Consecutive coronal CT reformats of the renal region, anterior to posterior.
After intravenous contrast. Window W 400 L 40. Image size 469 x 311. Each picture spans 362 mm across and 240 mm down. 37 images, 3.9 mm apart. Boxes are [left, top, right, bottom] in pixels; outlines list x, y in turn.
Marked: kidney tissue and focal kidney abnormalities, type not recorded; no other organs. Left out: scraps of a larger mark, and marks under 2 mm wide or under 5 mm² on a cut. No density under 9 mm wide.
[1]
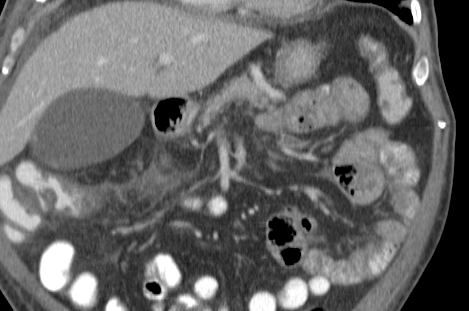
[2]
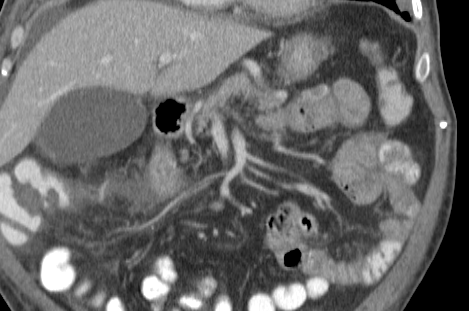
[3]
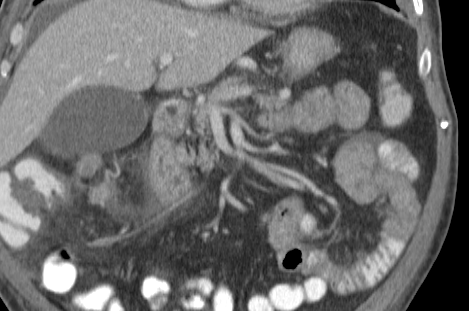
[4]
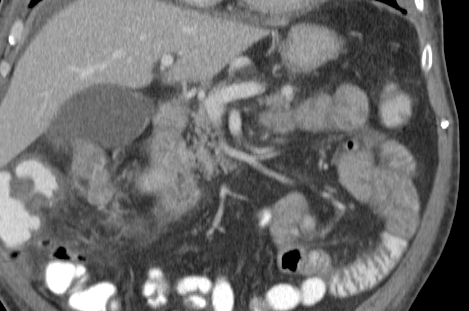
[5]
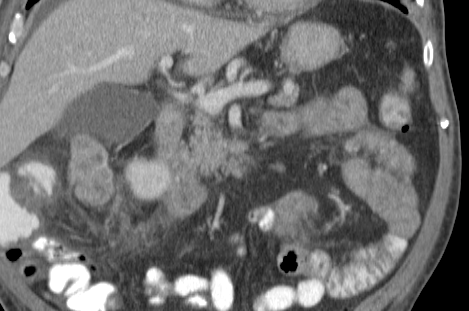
Right kidney: first seen on image 4. The right kidney shows a focal lesion that goes on past image 5.
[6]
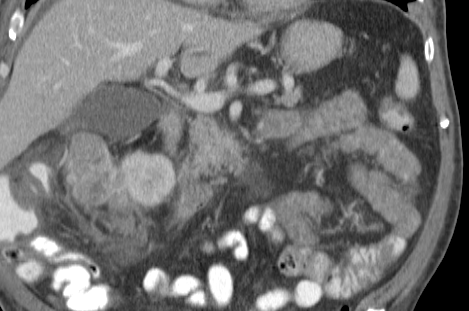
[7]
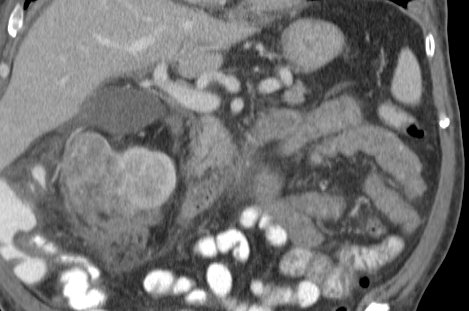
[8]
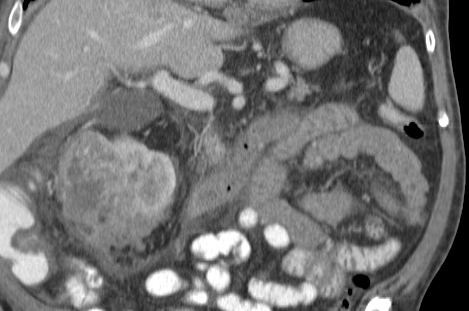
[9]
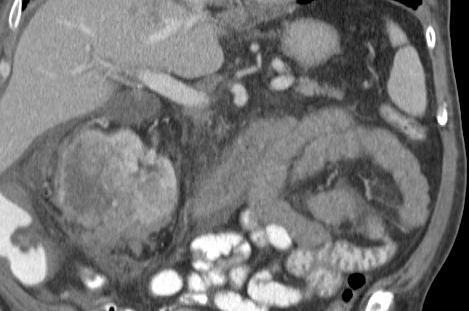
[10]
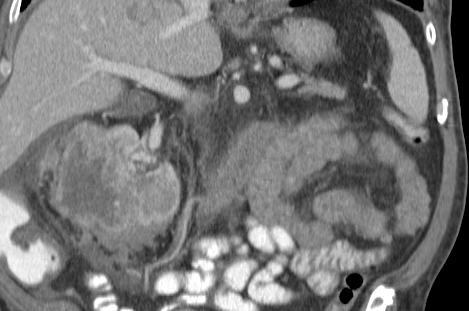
Image 9: right kidney outline [120, 130, 129, 130, 136, 134, 145, 146, 160, 153, 170, 160, 175, 169, 177, 183, 169, 177, 157, 173, 152, 173, 155, 169, 150, 164, 143, 163, 140, 165, 144, 168, 145, 173, 137, 173, 131, 171, 136, 166, 132, 163, 134, 160, 131, 156, 125, 152, 123, 145, 114, 142, 101, 134, 101, 131, 113, 133]. The right kidney shows a focal lesion that goes on past image 10.
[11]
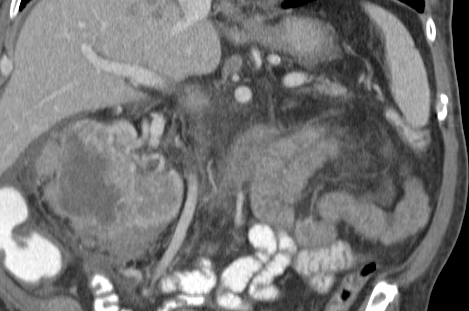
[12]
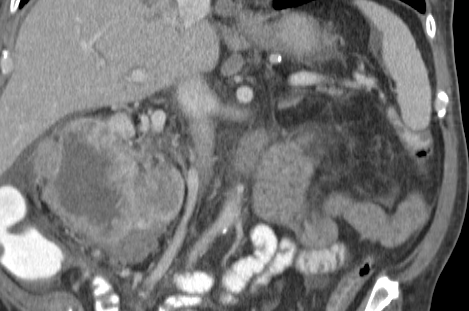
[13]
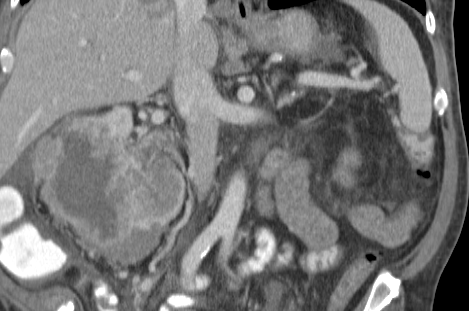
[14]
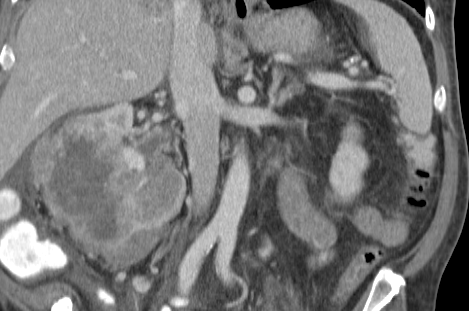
The left kidney comes into view on image 13. The right kidney shows a focal lesion that goes on past image 14.
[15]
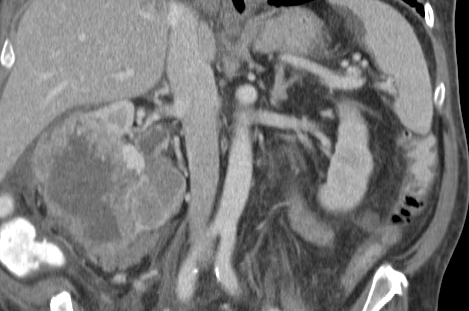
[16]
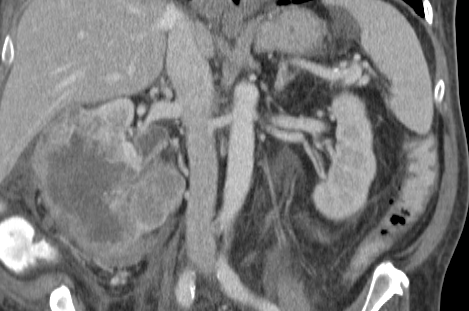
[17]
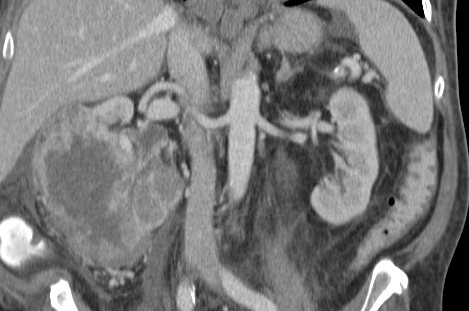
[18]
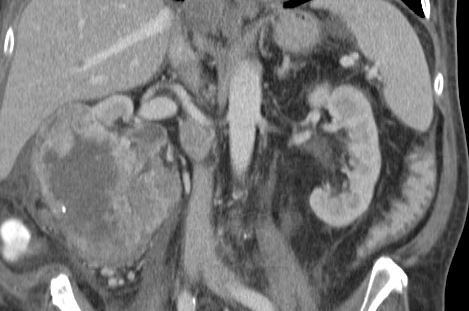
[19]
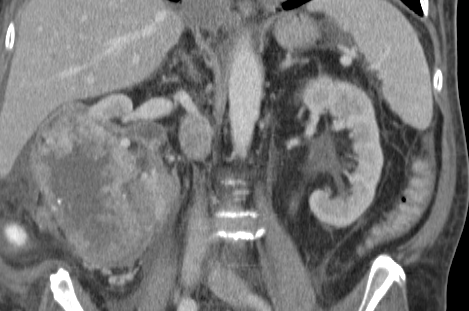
On image 17, right kidney outline [118, 95, 128, 96, 132, 101, 133, 114, 131, 119, 128, 122, 119, 121, 117, 123, 112, 124, 104, 117, 99, 117, 97, 115, 91, 114, 92, 110, 103, 102] and left kidney [309, 86, 381, 228]. A focal lesion on the right continues beyond image 19.
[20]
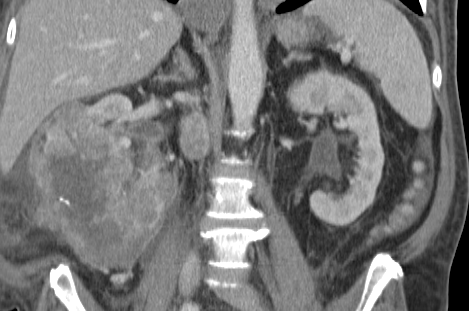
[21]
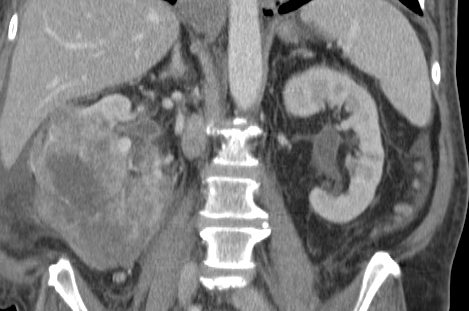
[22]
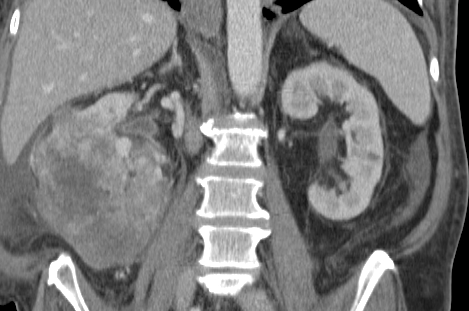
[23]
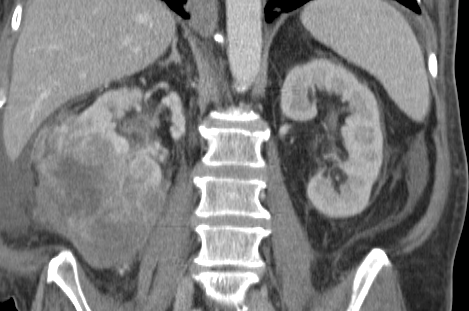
Image 22: left kidney [279, 60, 385, 222]. 6 mm focal lesion of the left kidney, lateral part, at the junction of the lower pole and mid portion, on image 22 at [368, 153, 378, 161]. The right kidney shows a focal lesion that goes on past image 23.
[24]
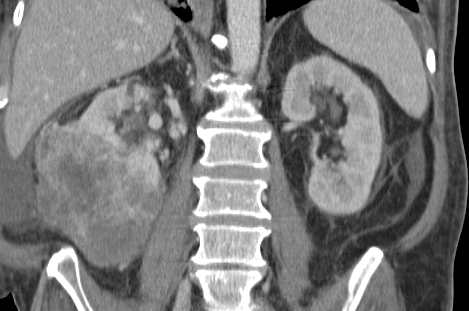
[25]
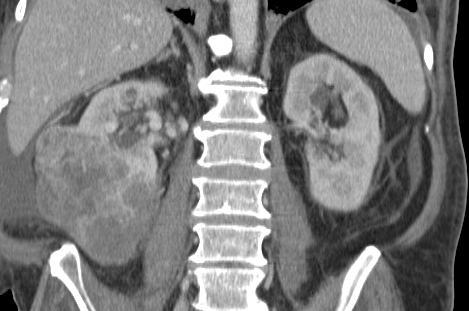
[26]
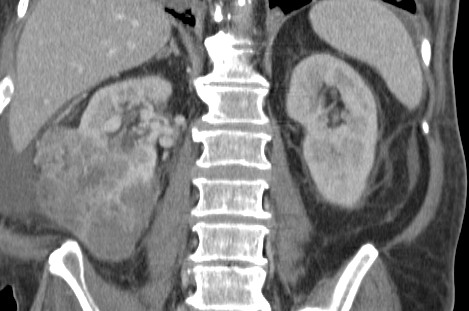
On image 26, left kidney [284, 50, 380, 210]. 11 mm focal lesion of the right kidney, on images 23 to 25, widest on image 24 at [124, 82, 137, 98]. A further focal lesion on the right goes on past image 26.
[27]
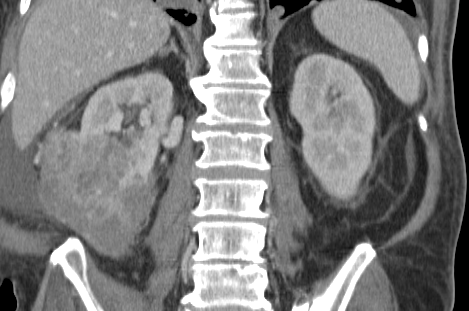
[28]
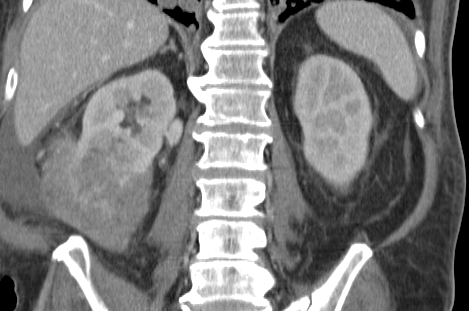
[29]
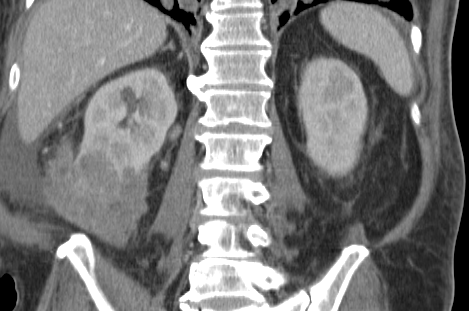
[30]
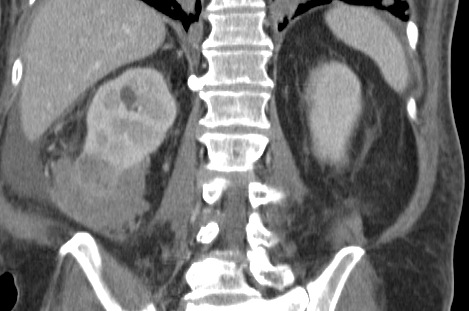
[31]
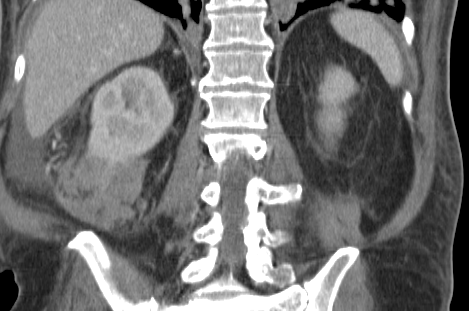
On image 29, right kidney outline [147, 66, 154, 66, 163, 72, 167, 77, 167, 80, 175, 96, 177, 105, 175, 120, 168, 130, 163, 141, 163, 145, 159, 152, 149, 163, 149, 165, 141, 165, 139, 167, 140, 170, 134, 170, 129, 165, 118, 165, 118, 160, 105, 160, 103, 159, 102, 154, 79, 153, 79, 150, 82, 148, 82, 142, 85, 133, 85, 111, 93, 95, 110, 80, 113, 80, 119, 76, 123, 76, 128, 72, 145, 68] and left kidney [296, 55, 370, 179]. The right kidney shows a focal lesion that goes on past image 31. The left kidney ends on image 31.
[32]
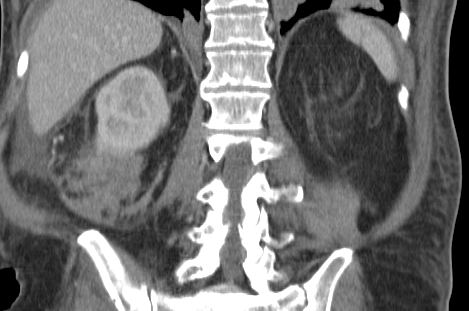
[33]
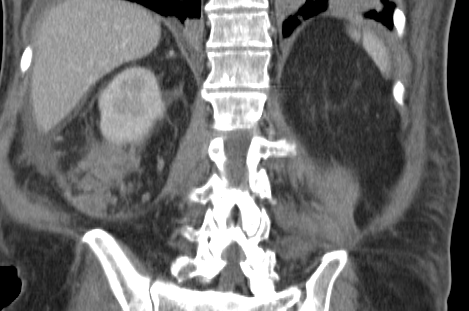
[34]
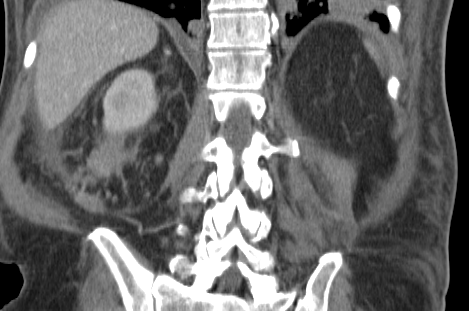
The right kidney shows a focal lesion that goes on past image 34.
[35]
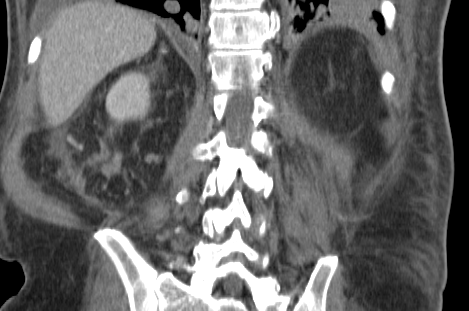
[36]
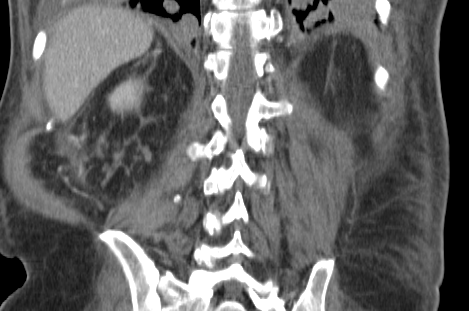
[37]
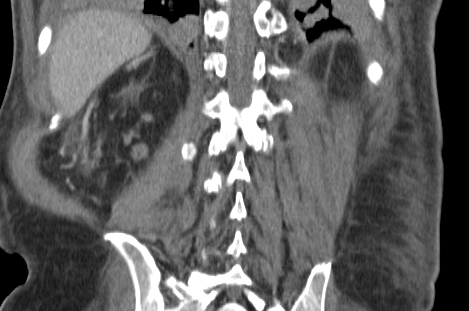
Focal lesion of the right kidney, 136 mm, seen from image 2 to 36; on image 19 it is at outline [67, 101, 79, 101, 85, 105, 89, 105, 90, 112, 92, 114, 98, 117, 104, 117, 106, 119, 106, 122, 108, 124, 102, 126, 104, 126, 105, 130, 117, 134, 119, 136, 127, 136, 131, 140, 131, 146, 128, 149, 128, 150, 130, 152, 139, 154, 136, 159, 140, 165, 162, 165, 178, 177, 181, 183, 180, 188, 177, 191, 177, 193, 179, 195, 175, 199, 177, 201, 175, 210, 177, 214, 175, 214, 163, 223, 165, 224, 163, 230, 170, 235, 168, 235, 162, 242, 154, 245, 153, 247, 145, 251, 140, 260, 136, 261, 132, 266, 121, 266, 118, 268, 110, 268, 108, 270, 92, 268, 89, 263, 83, 262, 79, 257, 76, 257, 72, 254, 73, 250, 69, 249, 68, 244, 65, 242, 63, 239, 64, 237, 62, 235, 53, 235, 51, 233, 51, 230, 33, 223, 35, 220, 33, 217, 33, 212, 36, 212, 42, 204, 41, 195, 37, 191, 39, 187, 39, 184, 34, 182, 36, 178, 29, 171, 31, 166, 29, 160, 32, 158, 28, 154, 32, 151, 32, 149, 30, 147, 37, 139, 36, 135, 40, 131, 39, 129, 49, 119, 49, 116, 53, 111]; about 50 HU inside. The right kidney ends on image 36.
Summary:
Right kidney: about 200 mL of kidney tissue, two marked focal lesions.
The left kidney measures about 14 cm from pole to pole (tissue volume about 260 mL), with one marked focal lesion.